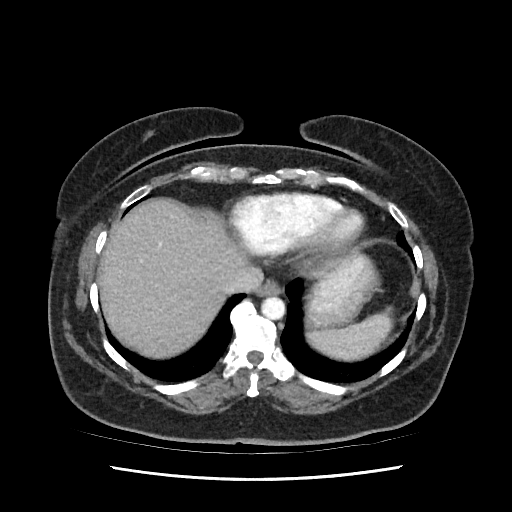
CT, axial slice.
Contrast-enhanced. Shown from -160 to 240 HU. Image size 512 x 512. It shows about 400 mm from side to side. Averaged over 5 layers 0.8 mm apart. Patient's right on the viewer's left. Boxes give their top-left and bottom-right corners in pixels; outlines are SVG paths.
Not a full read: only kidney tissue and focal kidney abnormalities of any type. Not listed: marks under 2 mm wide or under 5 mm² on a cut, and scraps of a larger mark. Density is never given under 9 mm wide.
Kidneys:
This slice is about 5 cm above the level of the kidneys and shows no kidney.